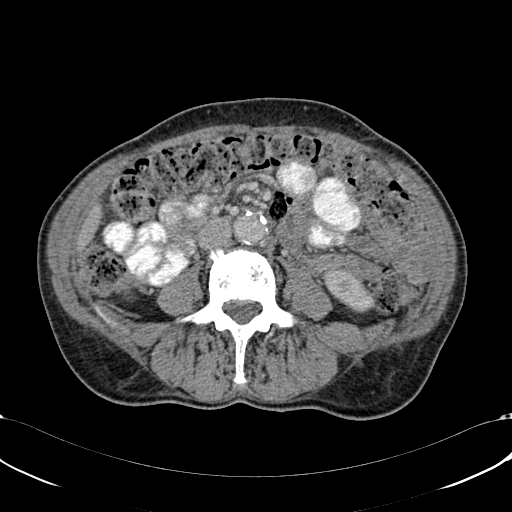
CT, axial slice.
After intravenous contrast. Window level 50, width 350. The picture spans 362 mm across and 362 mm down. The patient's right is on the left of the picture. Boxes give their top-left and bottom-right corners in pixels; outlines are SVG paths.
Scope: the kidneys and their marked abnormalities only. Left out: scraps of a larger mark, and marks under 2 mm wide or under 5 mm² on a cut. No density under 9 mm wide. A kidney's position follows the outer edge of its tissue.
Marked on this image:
No right kidney on this image. Left kidney tissue: outline M336 269H345L352 273L359 280L360 283L369 291L373 297V306L369 311L362 313L354 311L337 299L328 290L326 277L331 271Z, at the level of its lower pole.
No lesion is recorded in the left kidney on this cut.